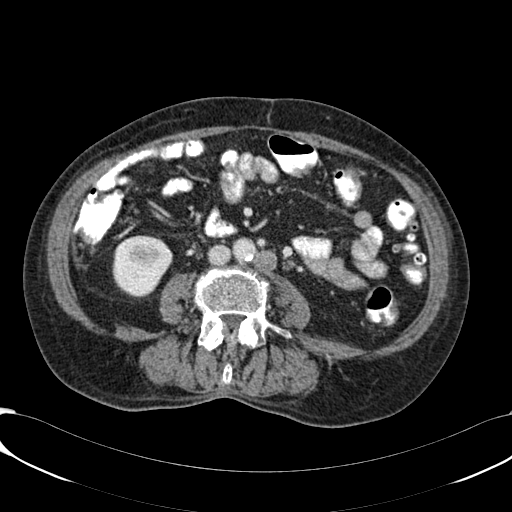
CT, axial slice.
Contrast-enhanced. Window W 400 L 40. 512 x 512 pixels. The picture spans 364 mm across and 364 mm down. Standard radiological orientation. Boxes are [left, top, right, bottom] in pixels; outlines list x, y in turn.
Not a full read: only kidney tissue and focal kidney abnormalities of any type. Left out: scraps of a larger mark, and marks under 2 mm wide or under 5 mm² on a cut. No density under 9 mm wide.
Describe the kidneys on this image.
Right kidney tissue: outline [137, 236, 151, 237, 160, 240, 158, 241, 164, 243, 163, 245, 165, 248, 166, 250, 167, 247, 172, 254, 172, 260, 171, 258, 168, 268, 162, 275, 158, 284, 152, 291, 143, 296, 132, 296, 128, 294, 119, 285, 117, 281, 116, 249, 126, 241, 126, 239, 130, 239, 131, 237]; the slice crosses its lower pole. The left kidney is not seen on this cut.
No focal lesion is recorded in the right kidney on this cut.